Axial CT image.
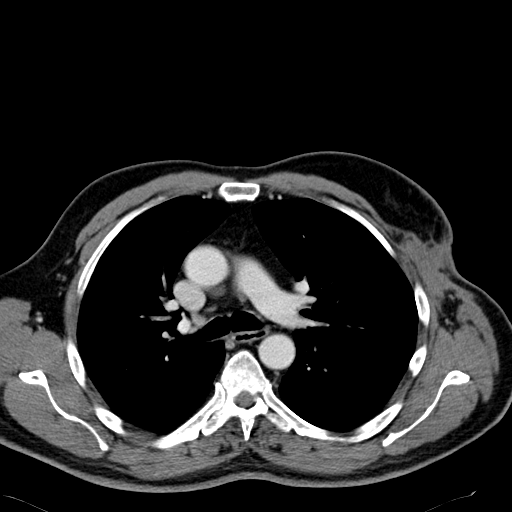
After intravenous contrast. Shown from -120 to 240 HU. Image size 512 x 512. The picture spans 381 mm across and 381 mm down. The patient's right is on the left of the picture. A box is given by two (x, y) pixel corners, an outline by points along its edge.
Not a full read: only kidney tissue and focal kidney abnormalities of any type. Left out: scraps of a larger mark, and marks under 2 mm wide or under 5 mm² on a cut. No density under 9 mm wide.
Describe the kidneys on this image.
The slice lies above the level of the kidneys, by roughly 17 cm; no kidney tissue is cut.